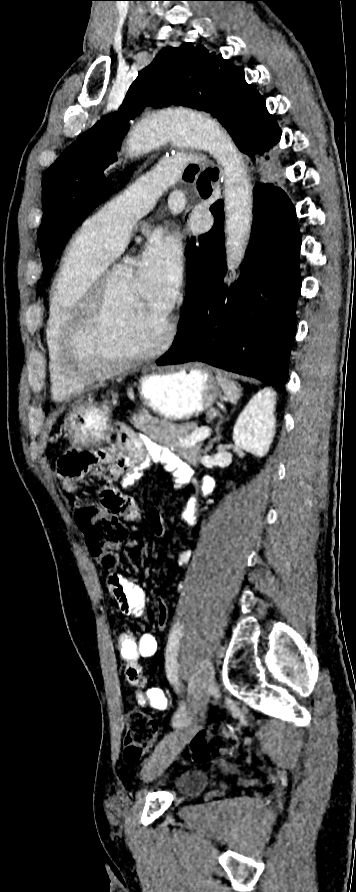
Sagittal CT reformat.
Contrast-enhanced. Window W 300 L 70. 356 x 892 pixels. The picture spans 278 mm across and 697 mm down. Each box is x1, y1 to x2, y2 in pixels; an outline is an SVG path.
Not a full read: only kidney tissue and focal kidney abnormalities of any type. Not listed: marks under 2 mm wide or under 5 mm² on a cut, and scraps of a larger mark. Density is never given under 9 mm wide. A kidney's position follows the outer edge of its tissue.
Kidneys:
Left kidney tissue: x1=231 y1=385 x2=277 y2=457.
The left kidney shows no marked lesion here.